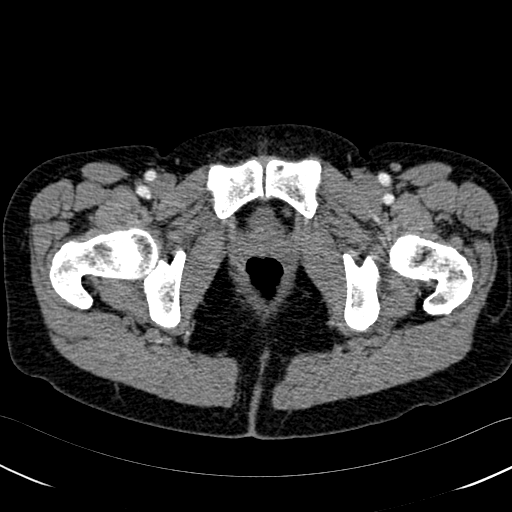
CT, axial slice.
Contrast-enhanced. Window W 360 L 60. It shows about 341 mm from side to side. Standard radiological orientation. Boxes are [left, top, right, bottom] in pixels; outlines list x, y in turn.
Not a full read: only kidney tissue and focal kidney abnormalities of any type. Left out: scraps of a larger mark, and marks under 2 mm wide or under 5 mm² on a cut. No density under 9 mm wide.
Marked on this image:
This slice is about 20 cm below the level of the kidneys and shows no kidney.